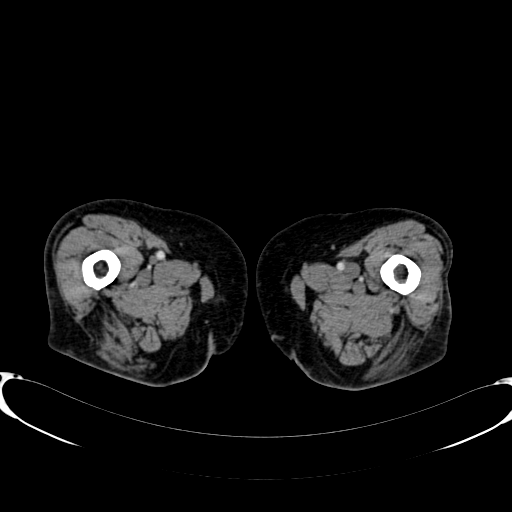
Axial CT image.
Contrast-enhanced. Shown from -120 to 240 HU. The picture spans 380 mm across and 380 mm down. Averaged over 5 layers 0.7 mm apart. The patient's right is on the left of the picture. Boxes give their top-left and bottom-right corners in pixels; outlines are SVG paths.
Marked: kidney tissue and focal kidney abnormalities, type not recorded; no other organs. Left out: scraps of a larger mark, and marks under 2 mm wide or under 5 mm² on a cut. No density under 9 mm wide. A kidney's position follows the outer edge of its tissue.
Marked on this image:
No kidney is on this slice, which lies roughly 24 cm below the level of the kidney.